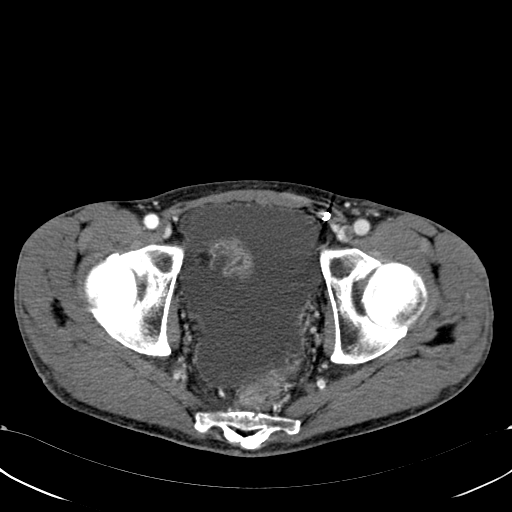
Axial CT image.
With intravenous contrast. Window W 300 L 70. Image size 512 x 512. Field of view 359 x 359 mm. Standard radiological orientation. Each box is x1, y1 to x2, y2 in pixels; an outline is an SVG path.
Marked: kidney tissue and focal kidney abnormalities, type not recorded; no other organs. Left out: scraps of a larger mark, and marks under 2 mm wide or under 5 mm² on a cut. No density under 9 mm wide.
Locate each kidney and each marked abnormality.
No kidney is on this slice, which lies roughly 14 cm below the level of the kidney.